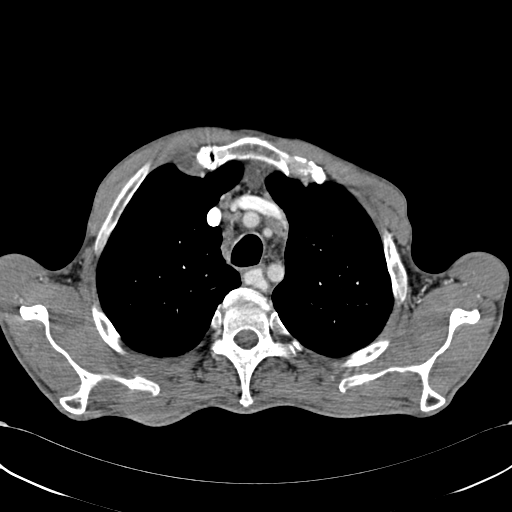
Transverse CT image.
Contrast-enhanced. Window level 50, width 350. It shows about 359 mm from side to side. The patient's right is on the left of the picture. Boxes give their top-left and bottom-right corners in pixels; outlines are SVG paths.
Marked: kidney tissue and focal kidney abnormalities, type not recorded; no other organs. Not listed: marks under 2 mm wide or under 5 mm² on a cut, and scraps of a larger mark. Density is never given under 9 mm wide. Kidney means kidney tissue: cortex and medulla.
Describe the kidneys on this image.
This slice is about 26 cm above the level of the kidney and shows no kidney.